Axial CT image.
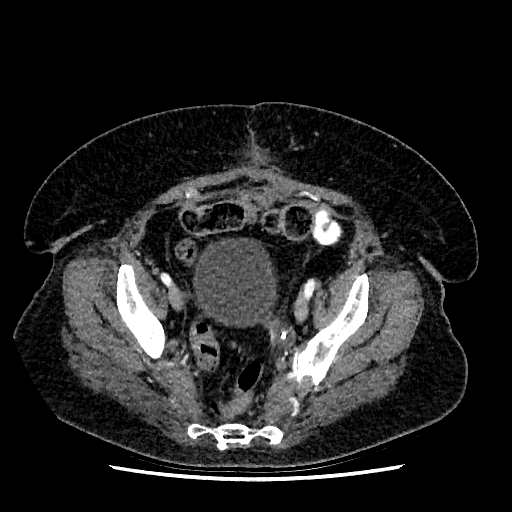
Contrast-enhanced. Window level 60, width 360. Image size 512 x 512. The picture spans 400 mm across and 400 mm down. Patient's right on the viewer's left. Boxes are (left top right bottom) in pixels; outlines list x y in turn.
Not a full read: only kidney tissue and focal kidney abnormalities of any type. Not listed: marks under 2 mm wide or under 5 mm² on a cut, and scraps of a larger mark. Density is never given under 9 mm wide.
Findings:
No kidney is on this slice, which lies roughly 9 cm below the level of the kidneys.